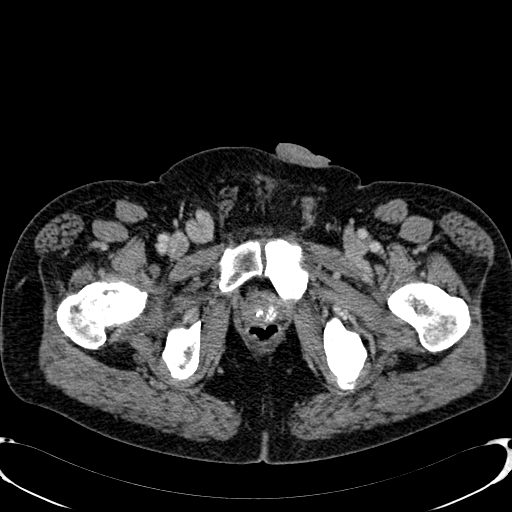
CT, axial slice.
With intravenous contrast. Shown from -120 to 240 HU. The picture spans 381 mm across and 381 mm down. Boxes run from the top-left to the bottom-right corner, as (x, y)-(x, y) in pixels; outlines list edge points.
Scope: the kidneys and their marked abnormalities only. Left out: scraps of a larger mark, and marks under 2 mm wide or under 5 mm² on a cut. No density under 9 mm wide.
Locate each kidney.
This slice is roughly 20 cm below the level of the kidneys and shows no kidney.
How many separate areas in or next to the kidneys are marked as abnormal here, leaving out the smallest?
None.